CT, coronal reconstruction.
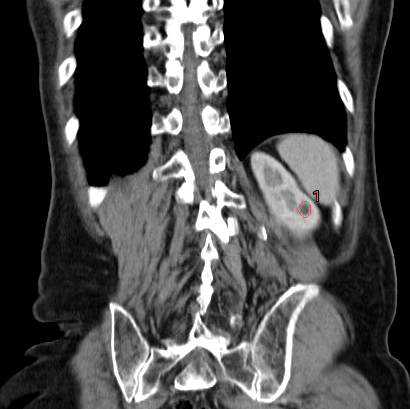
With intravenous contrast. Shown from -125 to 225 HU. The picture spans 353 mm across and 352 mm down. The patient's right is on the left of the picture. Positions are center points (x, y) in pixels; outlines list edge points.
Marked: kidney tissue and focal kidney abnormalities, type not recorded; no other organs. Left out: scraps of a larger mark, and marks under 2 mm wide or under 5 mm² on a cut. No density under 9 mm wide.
No right kidney on this image. Left kidney tissue: outline (256, 152) (269, 154) (282, 164) (292, 175) (300, 189) (315, 202) (320, 212) (320, 221) (312, 232) (307, 235) (297, 235) (295, 233) (292, 233) (271, 212) (259, 188) (251, 166) (251, 157).
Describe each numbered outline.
1. The left kidney has a focal abnormality of 1.1 x 0.9 cm, lateral part, attenuation near 10 HU, near water density.